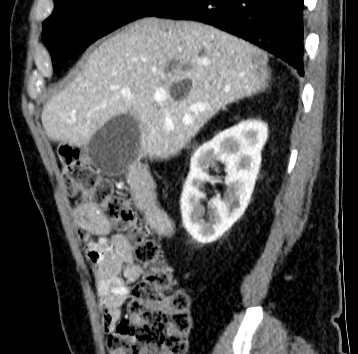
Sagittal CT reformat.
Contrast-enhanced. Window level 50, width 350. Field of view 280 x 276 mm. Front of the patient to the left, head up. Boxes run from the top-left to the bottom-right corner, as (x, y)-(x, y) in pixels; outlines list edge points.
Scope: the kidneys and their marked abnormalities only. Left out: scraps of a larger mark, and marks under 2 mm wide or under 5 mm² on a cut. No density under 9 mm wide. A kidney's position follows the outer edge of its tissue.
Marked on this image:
Right kidney tissue: (179, 118)-(270, 247).
[{"finding": "abnormality", "kidney": "right", "notes": "seen only at its margin on this cut", "location": "(189, 141)-(201, 155)"}]